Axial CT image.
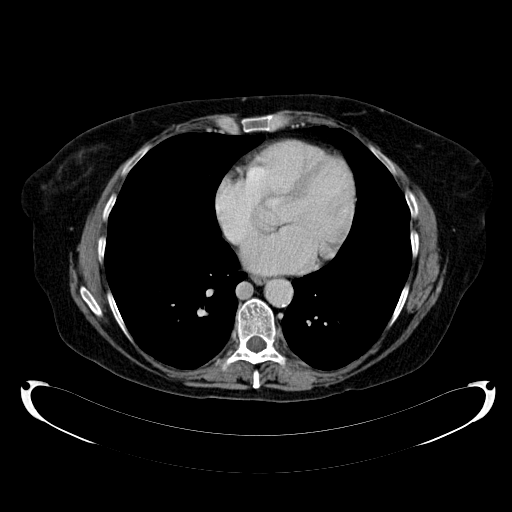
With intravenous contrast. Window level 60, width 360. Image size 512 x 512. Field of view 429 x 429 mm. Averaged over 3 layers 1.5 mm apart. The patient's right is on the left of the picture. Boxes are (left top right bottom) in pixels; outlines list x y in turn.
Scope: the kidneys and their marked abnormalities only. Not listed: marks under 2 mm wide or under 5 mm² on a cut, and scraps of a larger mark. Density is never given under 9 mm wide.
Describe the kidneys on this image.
No kidney is on this slice, which lies about 9 cm above the level of the kidney.